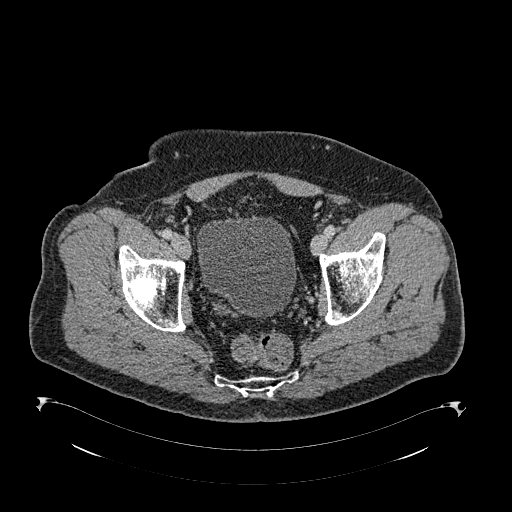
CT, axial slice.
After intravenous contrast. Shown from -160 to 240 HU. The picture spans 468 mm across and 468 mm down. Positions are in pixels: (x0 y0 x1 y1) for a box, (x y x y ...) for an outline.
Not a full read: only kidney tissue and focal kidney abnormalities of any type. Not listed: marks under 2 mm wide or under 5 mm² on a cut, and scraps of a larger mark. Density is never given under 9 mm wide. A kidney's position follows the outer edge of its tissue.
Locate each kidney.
No kidney is on this slice, which lies about 18 cm below the level of the kidneys.
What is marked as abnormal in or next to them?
None.